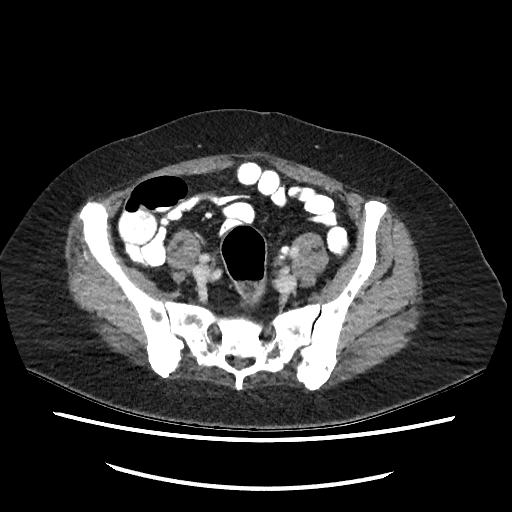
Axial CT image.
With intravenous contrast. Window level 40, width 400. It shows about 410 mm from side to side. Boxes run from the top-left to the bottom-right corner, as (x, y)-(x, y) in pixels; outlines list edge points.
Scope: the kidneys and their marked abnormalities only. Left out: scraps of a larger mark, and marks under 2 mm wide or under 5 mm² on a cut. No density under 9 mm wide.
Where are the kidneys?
This slice is about 4 cm below the level of the kidneys and shows no kidney.
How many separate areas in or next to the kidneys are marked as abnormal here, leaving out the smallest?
None.